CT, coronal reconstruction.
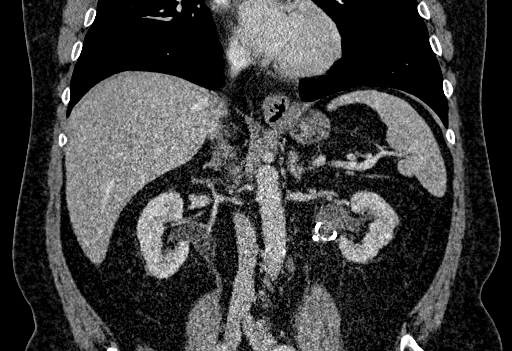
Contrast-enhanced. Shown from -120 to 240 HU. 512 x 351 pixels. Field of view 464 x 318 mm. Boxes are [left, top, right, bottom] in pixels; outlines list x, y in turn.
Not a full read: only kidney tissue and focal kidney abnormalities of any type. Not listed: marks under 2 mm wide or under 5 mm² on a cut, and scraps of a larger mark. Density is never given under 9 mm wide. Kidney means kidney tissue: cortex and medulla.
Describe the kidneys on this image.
Right kidney tissue: outline [170, 191, 176, 192, 180, 196, 183, 209, 182, 218, 177, 224, 170, 222, 165, 225, 161, 244, 162, 251, 165, 254, 168, 250, 173, 250, 176, 247, 176, 245, 184, 242, 188, 244, 189, 252, 187, 254, 187, 259, 175, 273, 169, 278, 158, 279, 146, 267, 147, 261, 141, 253, 141, 244, 139, 236, 137, 234, 137, 229, 138, 223, 141, 218, 141, 213, 148, 203, 157, 196]. Left kidney tissue: outline [360, 191, 370, 191, 378, 194, 395, 210, 399, 223, 393, 231, 392, 240, 389, 242, 389, 244, 382, 247, 376, 256, 372, 259, 362, 262, 353, 262, 345, 259, 340, 250, 339, 240, 347, 239, 357, 244, 359, 244, 364, 240, 372, 227, 373, 218, 369, 216, 367, 212, 354, 212, 351, 209, 350, 197].
No focal abnormality is marked in either kidney on this image.